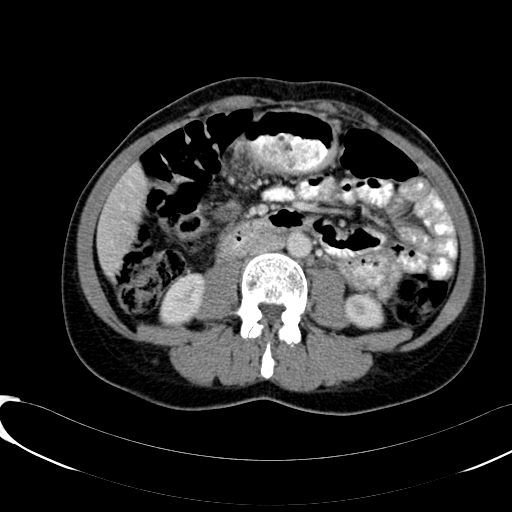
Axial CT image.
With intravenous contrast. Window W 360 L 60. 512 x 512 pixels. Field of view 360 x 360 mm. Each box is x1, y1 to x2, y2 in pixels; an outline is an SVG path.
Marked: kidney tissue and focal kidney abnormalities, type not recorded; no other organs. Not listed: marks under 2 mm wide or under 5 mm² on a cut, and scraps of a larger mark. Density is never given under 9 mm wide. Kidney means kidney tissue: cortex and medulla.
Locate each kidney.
Right kidney x1=159 y1=271 x2=207 y2=326, at the level of its lower pole. Left kidney tissue: x1=344 y1=292 x2=386 y2=331, at the level of its lower pole.
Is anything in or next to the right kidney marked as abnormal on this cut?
No. No lesion is recorded in the right kidney on this cut.
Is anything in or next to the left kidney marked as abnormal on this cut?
No. The left kidney shows no marked lesion here.